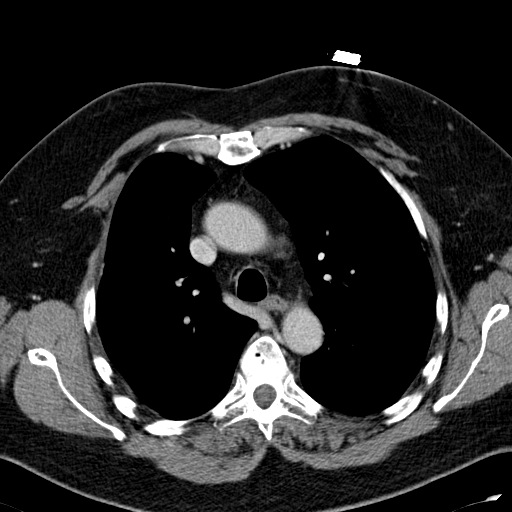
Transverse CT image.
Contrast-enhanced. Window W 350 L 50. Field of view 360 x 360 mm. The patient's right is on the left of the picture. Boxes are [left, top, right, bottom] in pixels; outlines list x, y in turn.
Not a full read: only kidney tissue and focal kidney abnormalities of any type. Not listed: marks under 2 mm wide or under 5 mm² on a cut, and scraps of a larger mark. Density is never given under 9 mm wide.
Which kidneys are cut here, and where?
The slice lies above the level of the kidneys, by about 18 cm; no kidney tissue is cut.
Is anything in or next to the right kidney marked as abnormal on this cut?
No.
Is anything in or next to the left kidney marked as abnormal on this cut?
No.